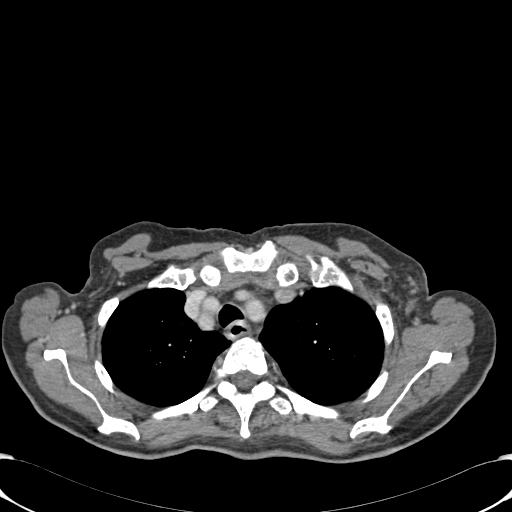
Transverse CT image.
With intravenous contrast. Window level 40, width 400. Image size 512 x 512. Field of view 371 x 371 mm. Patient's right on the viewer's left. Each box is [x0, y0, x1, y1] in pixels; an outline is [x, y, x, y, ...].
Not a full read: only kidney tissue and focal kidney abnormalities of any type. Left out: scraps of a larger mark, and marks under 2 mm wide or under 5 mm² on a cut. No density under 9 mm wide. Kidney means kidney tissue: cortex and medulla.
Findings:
The slice lies above the level of the kidneys, by roughly 25 cm; no kidney tissue is cut.